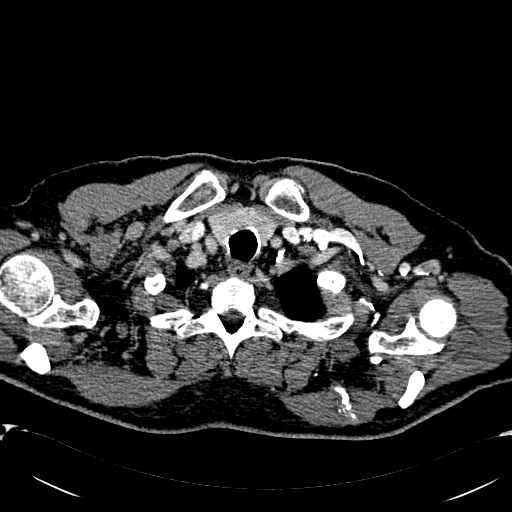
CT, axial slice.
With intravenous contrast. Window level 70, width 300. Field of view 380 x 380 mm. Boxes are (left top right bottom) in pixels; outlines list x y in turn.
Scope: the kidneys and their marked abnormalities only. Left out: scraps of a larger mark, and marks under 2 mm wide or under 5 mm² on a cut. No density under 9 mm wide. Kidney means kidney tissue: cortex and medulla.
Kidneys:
This slice is about 27 cm above the level of the kidney and shows no kidney.